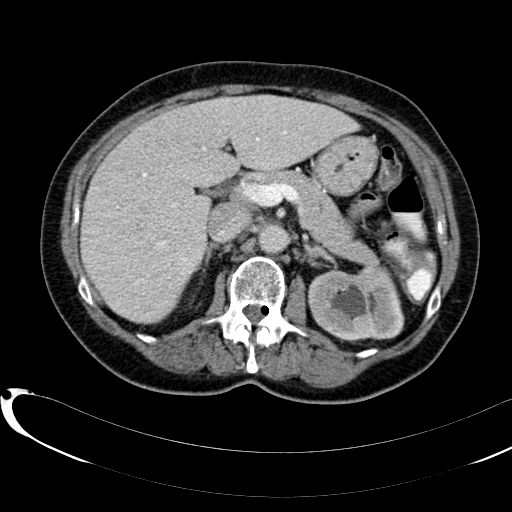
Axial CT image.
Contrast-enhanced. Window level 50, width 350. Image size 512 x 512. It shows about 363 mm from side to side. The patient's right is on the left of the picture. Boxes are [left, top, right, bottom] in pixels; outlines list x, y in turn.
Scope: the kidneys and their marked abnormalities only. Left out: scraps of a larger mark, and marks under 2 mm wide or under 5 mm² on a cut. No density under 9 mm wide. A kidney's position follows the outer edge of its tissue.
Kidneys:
No right kidney on this image. The left renal parenchyma is at [306, 266, 405, 342], cut through its upper pole.
No abnormality is recorded in the left kidney on this cut.